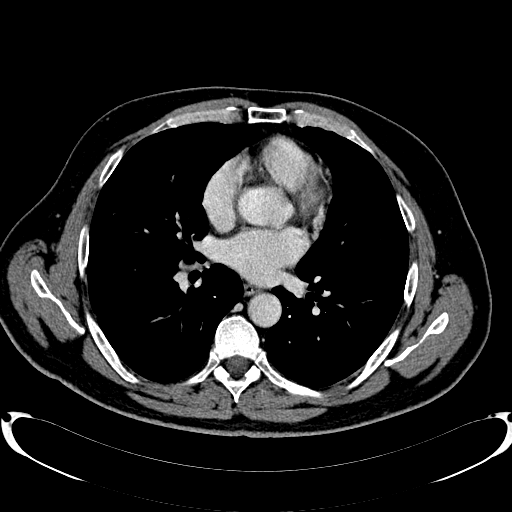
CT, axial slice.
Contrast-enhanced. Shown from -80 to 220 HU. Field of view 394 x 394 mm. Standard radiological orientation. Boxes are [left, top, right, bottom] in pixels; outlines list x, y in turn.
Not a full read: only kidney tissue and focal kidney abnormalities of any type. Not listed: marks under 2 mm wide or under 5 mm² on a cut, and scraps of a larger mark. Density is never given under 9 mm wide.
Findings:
No kidney is on this slice, which lies roughly 12 cm above the level of the kidneys.